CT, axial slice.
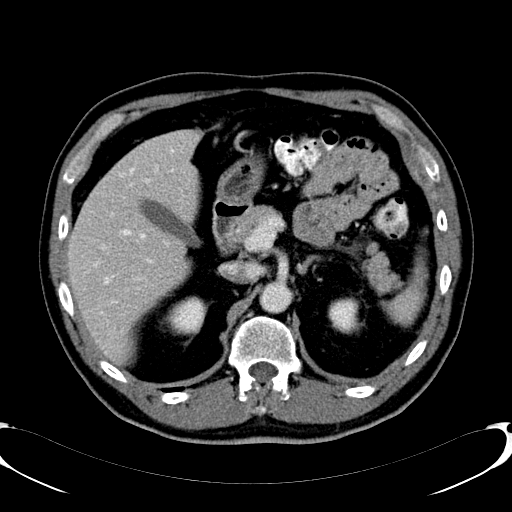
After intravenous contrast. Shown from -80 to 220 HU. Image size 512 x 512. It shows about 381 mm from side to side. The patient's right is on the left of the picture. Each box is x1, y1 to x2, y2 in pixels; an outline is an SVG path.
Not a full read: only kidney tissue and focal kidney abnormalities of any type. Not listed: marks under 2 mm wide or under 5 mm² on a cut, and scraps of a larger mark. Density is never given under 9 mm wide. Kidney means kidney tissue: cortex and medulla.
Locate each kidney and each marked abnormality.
Right kidney tissue: outline M189 300H199L202 302L204 306V317L202 324L198 328L190 329L189 331H183L182 329H176L173 327L171 322L168 320V317L171 315L173 310L177 306L183 304L184 302Z, at the level of its upper pole. Left kidney tissue: outline M345 299L354 300L358 304V315L355 325V329L353 331H345L336 328L333 326L329 318L331 305L336 301Z, cut through its upper pole.
No focal abnormality is marked in either kidney on this image.